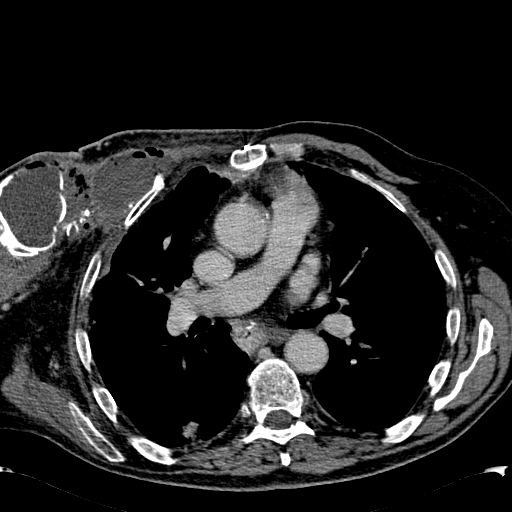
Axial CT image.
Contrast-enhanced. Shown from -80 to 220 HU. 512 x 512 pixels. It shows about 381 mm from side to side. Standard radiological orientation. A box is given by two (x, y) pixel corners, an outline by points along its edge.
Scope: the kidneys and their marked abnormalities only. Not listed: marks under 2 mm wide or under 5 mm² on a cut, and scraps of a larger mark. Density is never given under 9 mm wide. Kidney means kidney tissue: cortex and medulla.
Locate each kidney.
No kidney is on this slice, which lies roughly 14 cm above the level of the kidneys.
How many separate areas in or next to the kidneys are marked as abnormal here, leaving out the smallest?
None.